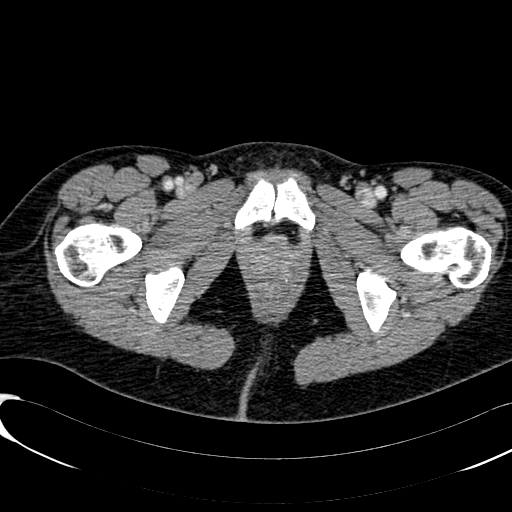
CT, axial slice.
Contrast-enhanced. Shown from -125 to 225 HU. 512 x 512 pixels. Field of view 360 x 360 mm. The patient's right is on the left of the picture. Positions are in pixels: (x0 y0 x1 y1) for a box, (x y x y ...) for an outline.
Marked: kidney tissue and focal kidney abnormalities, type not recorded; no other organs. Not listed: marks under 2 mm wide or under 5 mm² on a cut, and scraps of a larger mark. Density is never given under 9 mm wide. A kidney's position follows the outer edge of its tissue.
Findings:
This slice is roughly 19 cm below the level of the kidneys and shows no kidney.